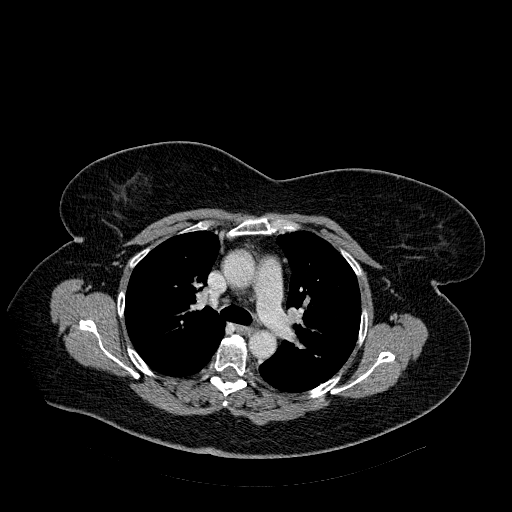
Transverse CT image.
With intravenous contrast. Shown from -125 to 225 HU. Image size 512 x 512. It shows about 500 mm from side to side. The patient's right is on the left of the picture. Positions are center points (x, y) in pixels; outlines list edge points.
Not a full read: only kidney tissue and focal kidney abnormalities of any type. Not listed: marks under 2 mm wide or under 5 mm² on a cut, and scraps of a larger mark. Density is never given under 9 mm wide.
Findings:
This slice is about 17 cm above the level of the kidneys and shows no kidney.